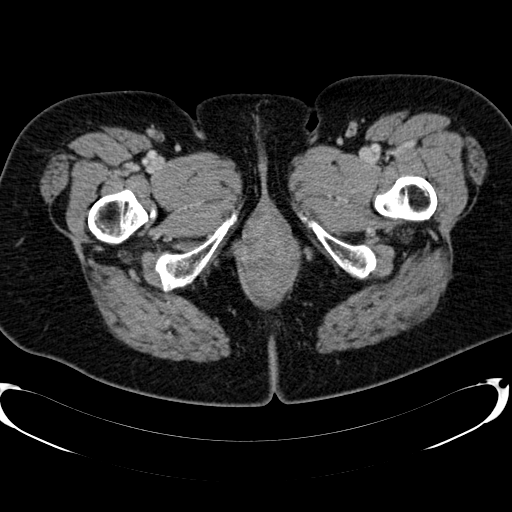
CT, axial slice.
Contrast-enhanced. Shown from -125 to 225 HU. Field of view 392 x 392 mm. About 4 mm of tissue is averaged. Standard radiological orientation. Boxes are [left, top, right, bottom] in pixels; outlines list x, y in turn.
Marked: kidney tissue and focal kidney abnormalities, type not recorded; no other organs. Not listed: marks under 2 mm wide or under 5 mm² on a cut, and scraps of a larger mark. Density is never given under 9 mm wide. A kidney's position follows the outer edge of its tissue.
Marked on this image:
No kidney is on this slice, which lies about 21 cm below the level of the kidneys.